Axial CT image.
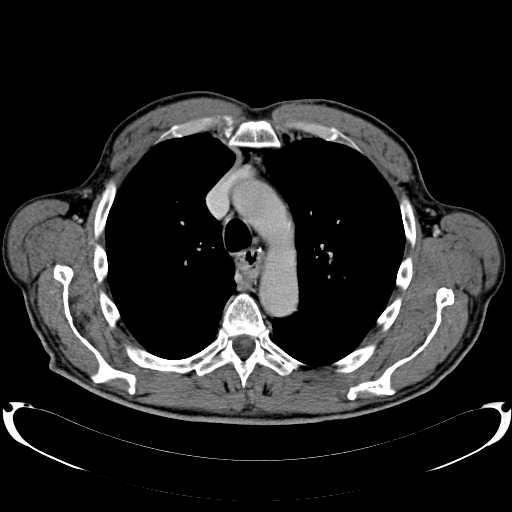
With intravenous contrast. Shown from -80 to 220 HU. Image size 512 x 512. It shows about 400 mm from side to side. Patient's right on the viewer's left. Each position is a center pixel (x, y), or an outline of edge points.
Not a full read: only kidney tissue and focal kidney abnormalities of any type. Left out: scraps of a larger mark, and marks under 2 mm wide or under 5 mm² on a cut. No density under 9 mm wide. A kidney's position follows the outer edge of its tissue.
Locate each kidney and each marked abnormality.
No kidney is on this slice, which lies about 14 cm above the level of the kidneys.